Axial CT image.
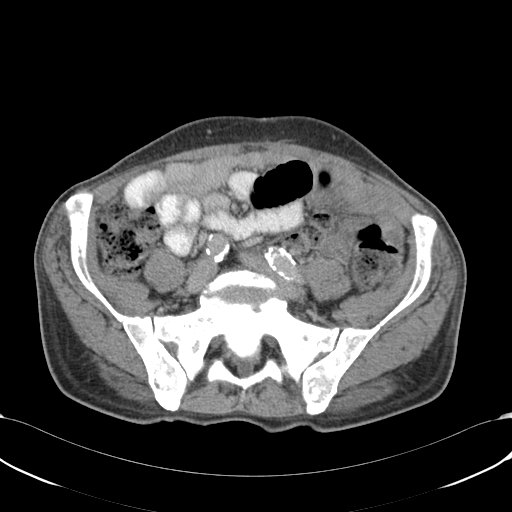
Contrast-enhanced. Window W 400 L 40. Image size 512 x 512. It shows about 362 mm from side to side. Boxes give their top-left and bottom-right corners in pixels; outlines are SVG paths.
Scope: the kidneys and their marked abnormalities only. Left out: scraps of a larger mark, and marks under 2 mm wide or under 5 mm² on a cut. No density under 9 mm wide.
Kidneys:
This slice is roughly 6 cm below the level of the kidneys and shows no kidney.